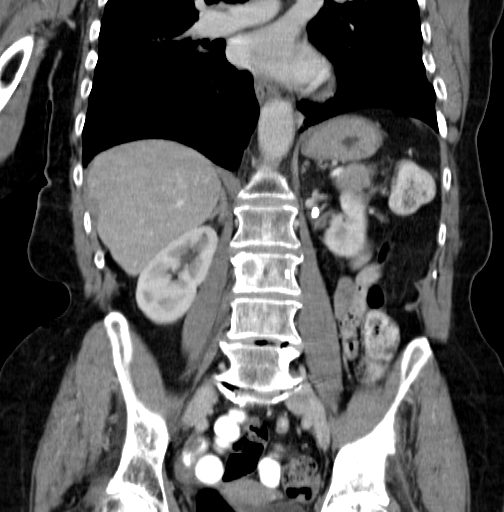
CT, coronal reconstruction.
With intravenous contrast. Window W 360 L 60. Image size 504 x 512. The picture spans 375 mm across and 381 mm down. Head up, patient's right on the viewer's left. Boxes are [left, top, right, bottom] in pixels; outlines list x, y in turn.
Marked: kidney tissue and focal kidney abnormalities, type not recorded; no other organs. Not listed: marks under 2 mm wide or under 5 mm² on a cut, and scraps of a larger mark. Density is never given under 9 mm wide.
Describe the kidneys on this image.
The right renal parenchyma is at [134, 224, 220, 325]. Left kidney [325, 192, 368, 258].
The left kidney shows no marked focal lesion here.